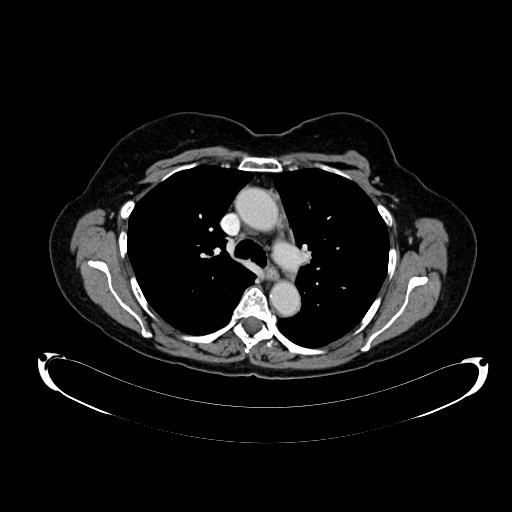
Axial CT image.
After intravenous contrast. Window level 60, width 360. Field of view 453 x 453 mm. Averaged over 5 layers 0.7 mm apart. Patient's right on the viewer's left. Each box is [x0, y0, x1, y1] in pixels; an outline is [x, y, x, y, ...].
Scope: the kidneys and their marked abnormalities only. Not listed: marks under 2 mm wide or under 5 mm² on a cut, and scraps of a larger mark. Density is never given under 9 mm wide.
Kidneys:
This slice is roughly 18 cm above the level of the kidneys and shows no kidney.